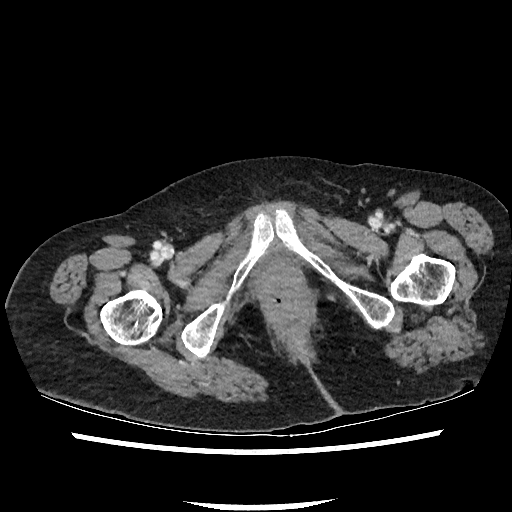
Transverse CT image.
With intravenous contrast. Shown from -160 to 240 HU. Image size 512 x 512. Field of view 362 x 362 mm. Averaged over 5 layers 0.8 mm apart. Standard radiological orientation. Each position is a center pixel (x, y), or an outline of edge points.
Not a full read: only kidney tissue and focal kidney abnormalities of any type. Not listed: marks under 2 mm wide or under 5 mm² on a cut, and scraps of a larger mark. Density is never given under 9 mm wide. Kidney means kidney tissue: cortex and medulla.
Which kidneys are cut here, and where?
This slice is about 20 cm below the level of the kidneys and shows no kidney.
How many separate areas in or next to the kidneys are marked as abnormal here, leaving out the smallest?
None.